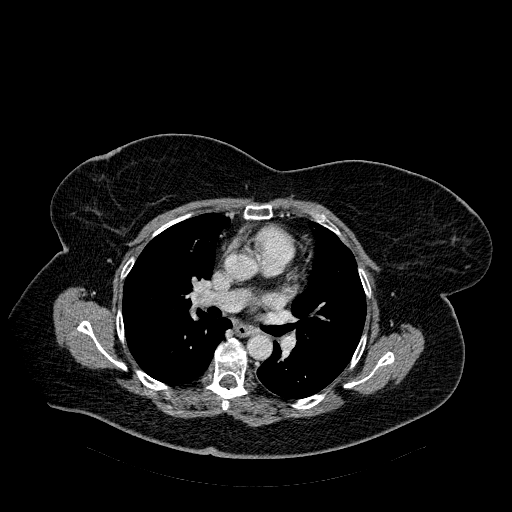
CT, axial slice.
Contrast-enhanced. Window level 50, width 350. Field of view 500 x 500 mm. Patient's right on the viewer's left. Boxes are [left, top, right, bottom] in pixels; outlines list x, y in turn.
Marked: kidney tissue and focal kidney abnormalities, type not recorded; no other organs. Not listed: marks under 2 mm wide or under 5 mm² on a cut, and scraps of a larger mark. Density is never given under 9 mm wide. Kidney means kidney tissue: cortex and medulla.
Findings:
This slice is roughly 15 cm above the level of the kidneys and shows no kidney.